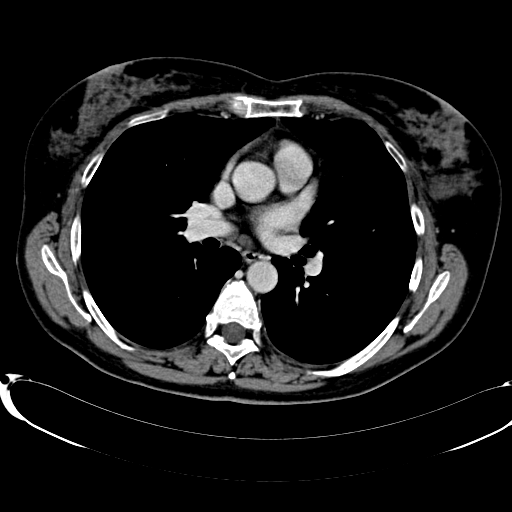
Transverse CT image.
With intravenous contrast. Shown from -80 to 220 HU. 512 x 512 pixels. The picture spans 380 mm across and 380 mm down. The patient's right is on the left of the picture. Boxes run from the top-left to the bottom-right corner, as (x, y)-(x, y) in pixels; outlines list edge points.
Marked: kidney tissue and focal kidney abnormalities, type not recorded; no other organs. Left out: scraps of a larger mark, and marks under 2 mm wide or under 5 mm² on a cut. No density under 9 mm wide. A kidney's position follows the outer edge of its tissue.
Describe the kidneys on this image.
The slice lies above the level of the kidneys, by roughly 16 cm; no kidney tissue is cut.